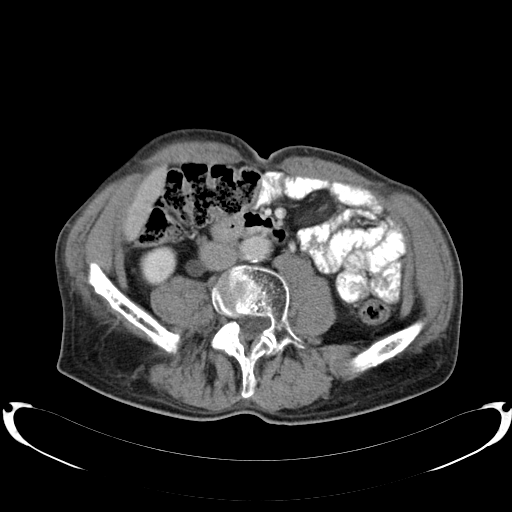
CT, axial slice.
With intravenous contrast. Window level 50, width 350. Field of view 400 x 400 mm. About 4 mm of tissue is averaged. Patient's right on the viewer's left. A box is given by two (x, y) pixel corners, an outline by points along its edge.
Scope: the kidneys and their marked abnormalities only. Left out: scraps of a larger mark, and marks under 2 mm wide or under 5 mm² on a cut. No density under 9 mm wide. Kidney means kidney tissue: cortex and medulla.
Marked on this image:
Right kidney tissue: outline (160, 247) (172, 248) (175, 252) (174, 271) (172, 275) (164, 282) (148, 283) (142, 273) (141, 265) (142, 259) (148, 252) (153, 251) (156, 248); the slice crosses its lower third. The left kidney is not seen on this cut.
The right kidney shows no marked focal lesion here.